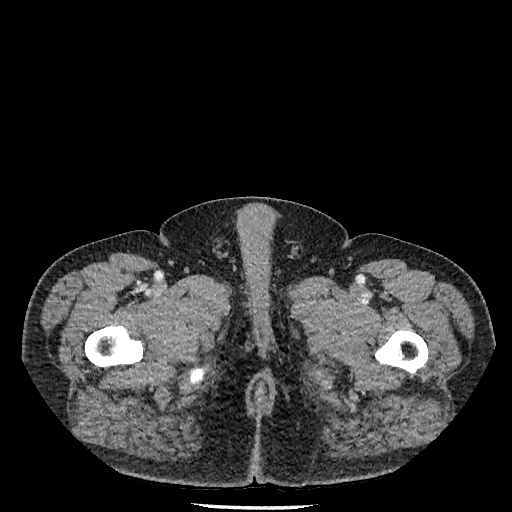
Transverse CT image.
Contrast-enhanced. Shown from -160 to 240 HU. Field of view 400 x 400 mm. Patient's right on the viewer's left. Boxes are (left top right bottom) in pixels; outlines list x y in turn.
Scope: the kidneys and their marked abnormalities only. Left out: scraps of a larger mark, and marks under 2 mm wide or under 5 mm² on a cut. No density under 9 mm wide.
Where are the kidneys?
This slice is roughly 23 cm below the level of the kidney and shows no kidney.
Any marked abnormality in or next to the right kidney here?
No.
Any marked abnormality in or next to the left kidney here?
No.